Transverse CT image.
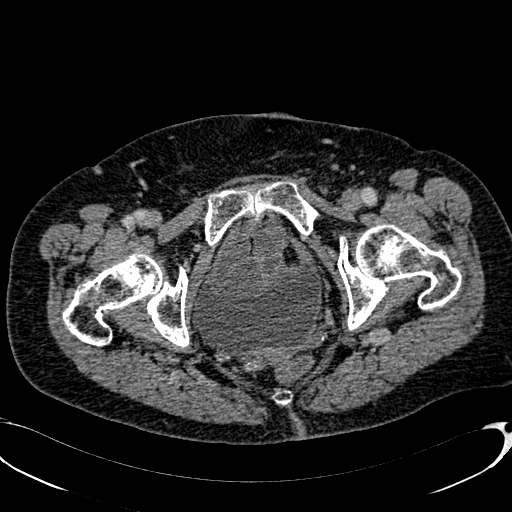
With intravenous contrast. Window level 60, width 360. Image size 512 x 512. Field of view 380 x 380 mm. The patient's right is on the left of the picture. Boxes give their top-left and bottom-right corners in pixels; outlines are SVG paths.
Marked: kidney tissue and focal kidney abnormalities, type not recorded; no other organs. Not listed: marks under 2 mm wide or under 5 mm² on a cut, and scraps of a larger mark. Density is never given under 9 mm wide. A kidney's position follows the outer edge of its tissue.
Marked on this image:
No kidney is on this slice, which lies about 14 cm below the level of the kidneys.